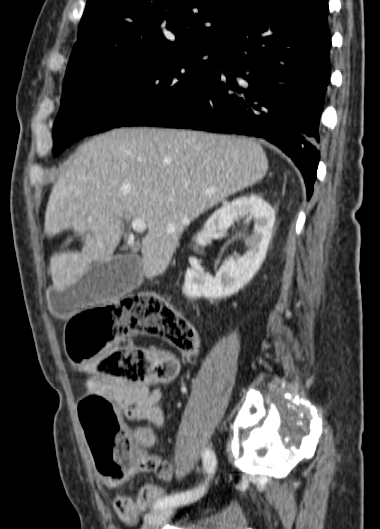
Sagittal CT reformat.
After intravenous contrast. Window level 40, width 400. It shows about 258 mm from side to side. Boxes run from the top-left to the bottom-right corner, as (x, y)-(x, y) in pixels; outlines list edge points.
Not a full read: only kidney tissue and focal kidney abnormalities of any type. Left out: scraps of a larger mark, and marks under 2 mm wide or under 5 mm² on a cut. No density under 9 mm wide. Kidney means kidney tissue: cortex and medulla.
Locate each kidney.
Right kidney tissue: (182, 193)-(277, 301).
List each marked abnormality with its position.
The right kidney shows no marked abnormality here.